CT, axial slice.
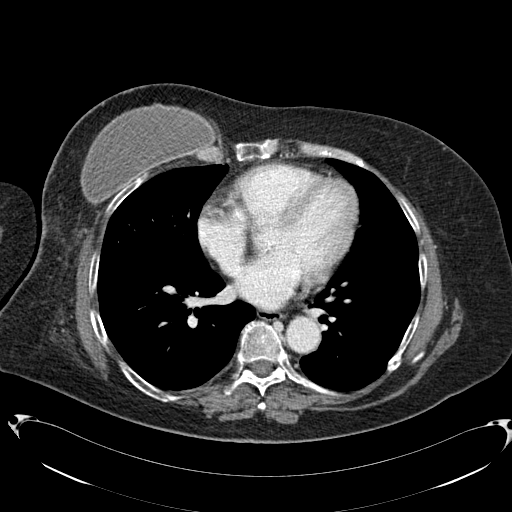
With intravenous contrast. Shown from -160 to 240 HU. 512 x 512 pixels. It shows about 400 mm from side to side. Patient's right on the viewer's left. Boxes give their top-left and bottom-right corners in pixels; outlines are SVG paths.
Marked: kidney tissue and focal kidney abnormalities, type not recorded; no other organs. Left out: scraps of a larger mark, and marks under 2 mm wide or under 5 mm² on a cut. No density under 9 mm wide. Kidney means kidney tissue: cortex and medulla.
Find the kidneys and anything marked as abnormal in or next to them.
No kidney is on this slice, which lies roughly 11 cm above the level of the kidneys.